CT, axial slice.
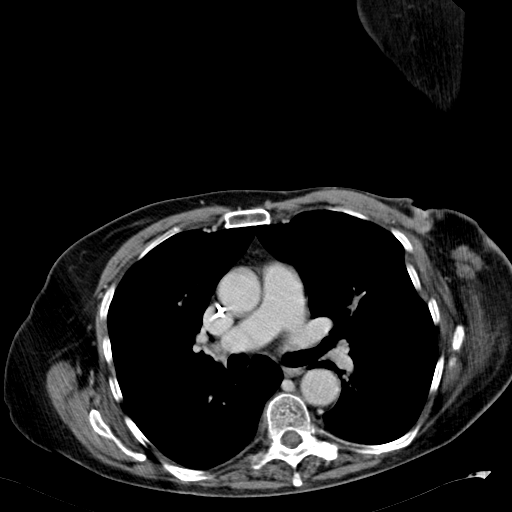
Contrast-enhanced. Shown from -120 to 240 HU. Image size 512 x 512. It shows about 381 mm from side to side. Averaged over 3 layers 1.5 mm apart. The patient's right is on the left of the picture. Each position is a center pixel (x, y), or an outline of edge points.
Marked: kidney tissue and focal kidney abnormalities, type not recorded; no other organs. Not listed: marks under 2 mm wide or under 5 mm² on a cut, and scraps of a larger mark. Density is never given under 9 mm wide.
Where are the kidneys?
No kidney is on this slice, which lies roughly 11 cm above the level of the kidneys.
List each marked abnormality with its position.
None.